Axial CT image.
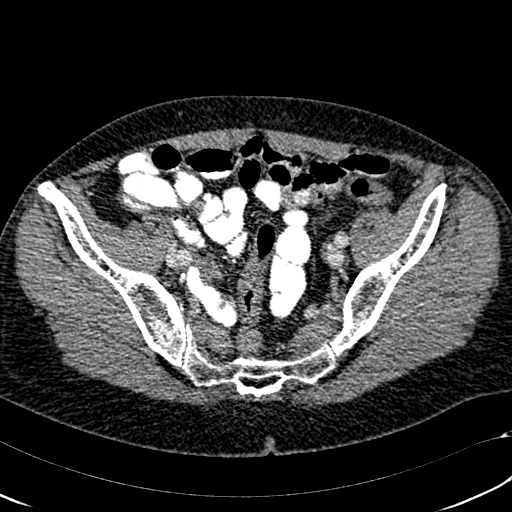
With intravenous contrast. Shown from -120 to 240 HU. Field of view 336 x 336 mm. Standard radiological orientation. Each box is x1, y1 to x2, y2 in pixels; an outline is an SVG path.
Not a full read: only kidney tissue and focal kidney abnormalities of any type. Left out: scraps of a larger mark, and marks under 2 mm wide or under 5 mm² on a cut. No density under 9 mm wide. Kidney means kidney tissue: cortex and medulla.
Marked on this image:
No kidney is on this slice, which lies roughly 10 cm below the level of the kidneys.